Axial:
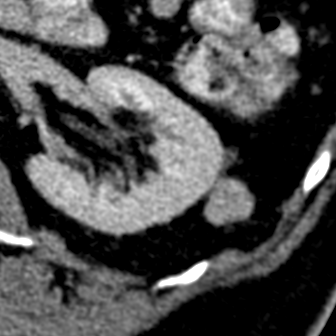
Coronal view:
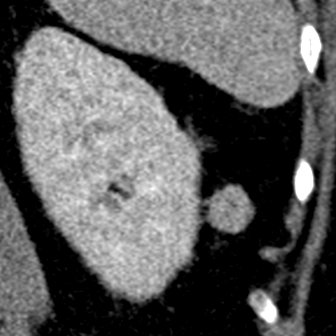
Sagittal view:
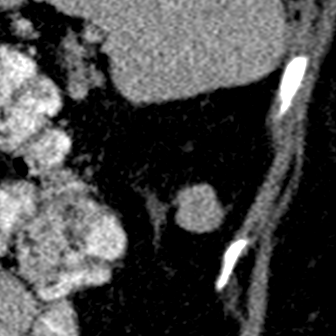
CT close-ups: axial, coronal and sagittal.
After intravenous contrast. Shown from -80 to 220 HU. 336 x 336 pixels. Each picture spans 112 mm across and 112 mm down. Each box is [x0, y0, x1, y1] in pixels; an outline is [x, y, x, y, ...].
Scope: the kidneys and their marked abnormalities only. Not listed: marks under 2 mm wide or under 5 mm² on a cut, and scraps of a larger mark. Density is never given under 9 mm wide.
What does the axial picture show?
Left kidney tissue: outline [101, 67, 124, 67, 135, 74, 141, 74, 146, 79, 160, 83, 187, 106, 193, 107, 193, 109, 205, 119, 212, 128, 224, 154, 224, 167, 221, 176, 212, 190, 195, 207, 164, 226, 151, 226, 147, 230, 138, 230, 132, 233, 107, 233, 88, 228, 57, 208, 35, 186, 29, 176, 28, 159, 31, 156, 45, 153, 50, 153, 62, 159, 68, 165, 88, 172, 98, 178, 115, 179, 129, 186, 140, 184, 151, 173, 156, 164, 156, 144, 151, 134, 149, 122, 144, 116, 138, 113, 131, 112, 126, 108, 105, 104, 97, 98, 91, 85, 91, 75, 95, 70]; the slice crosses its middle third.
1.6 x 1.5 cm abnormality of the left kidney, lateral part, at [207, 178, 255, 226]; attenuation near 85 HU, hypodense to the adjacent parenchyma (115 HU).
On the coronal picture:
The left renal parenchyma is at [14, 24, 206, 303].
The left kidney has an abnormality of 1.7 x 1.4 cm, lateral lower third, at [207, 182, 255, 236].
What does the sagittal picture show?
No left kidney tissue is outlined on this cut, only the abnormality.
1.7 x 1.6 cm abnormality of the left kidney, at [174, 182, 227, 235].
Axial [207, 178, 255, 226], coronal [207, 182, 255, 236] and sagittal [174, 182, 227, 235] show the same abnormality: left kidney, lateral lower third, 15 mm wide, 16 mm deep and 17 mm tall on these cuts.